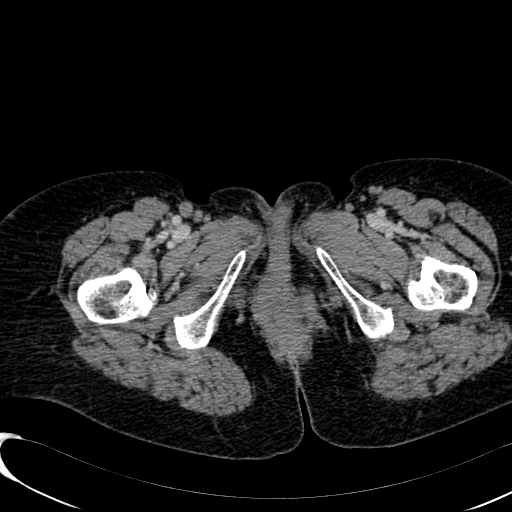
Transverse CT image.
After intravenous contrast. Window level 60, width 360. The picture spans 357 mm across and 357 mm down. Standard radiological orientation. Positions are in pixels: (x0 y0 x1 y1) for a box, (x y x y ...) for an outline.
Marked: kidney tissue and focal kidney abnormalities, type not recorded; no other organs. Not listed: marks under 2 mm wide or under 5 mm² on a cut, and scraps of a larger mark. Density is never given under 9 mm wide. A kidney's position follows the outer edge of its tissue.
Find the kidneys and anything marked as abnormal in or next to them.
This slice is about 21 cm below the level of the kidneys and shows no kidney.